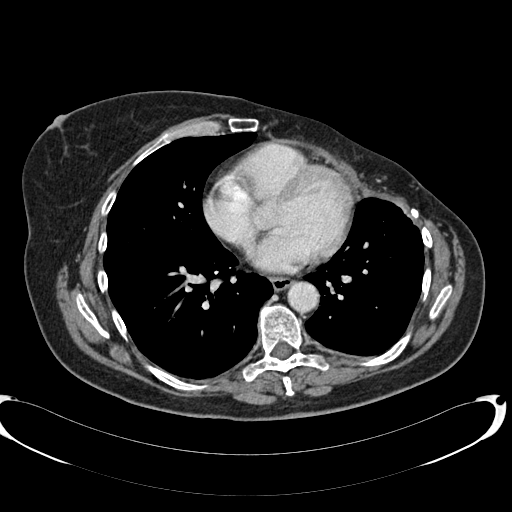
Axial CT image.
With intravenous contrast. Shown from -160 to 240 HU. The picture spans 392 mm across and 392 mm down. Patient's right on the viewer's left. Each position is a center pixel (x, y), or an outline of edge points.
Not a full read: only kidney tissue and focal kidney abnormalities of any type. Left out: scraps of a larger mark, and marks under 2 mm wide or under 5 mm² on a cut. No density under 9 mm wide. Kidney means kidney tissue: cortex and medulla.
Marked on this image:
No kidney is on this slice, which lies roughly 10 cm above the level of the kidneys.